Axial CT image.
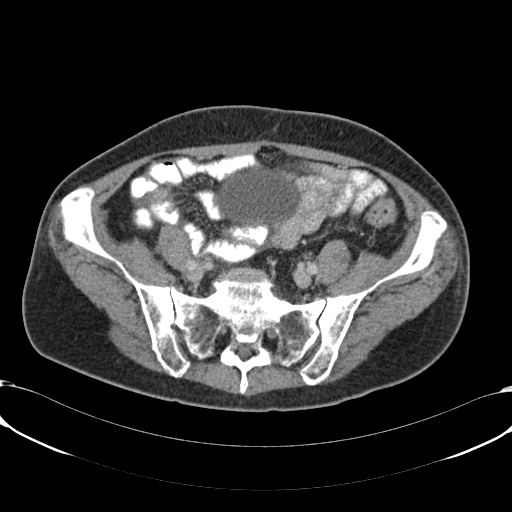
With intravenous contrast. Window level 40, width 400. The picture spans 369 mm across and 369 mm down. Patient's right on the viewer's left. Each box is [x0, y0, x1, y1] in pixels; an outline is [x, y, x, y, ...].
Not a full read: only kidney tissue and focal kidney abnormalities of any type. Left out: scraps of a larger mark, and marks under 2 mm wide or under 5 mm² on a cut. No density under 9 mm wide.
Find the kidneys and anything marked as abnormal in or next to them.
No kidney is on this slice, which lies roughly 8 cm below the level of the kidneys.